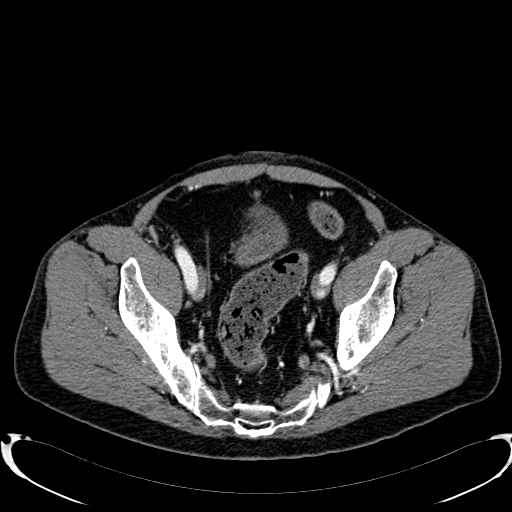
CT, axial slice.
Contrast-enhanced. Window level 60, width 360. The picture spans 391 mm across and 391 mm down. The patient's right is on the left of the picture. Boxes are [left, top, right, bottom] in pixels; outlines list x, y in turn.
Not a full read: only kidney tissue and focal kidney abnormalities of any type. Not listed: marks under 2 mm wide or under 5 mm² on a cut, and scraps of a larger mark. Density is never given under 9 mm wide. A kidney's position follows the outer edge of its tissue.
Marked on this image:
The slice lies below the level of the kidney, by roughly 11 cm; no kidney tissue is cut.